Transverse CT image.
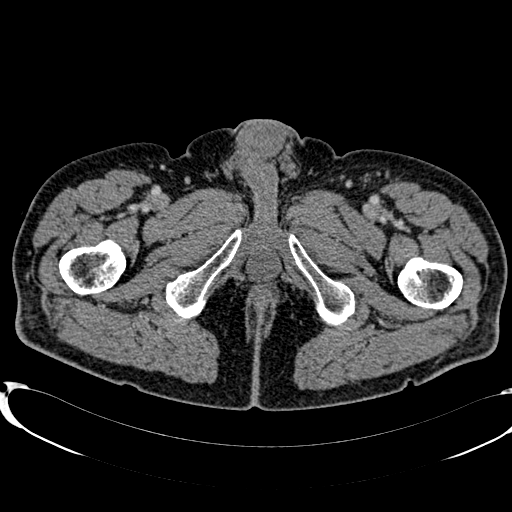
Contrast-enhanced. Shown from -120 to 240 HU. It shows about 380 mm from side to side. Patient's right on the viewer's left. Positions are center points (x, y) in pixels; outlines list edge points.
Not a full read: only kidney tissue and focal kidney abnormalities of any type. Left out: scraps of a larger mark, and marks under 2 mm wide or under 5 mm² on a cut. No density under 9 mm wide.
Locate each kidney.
No kidney is on this slice, which lies roughly 20 cm below the level of the kidney.
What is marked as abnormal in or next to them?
None.